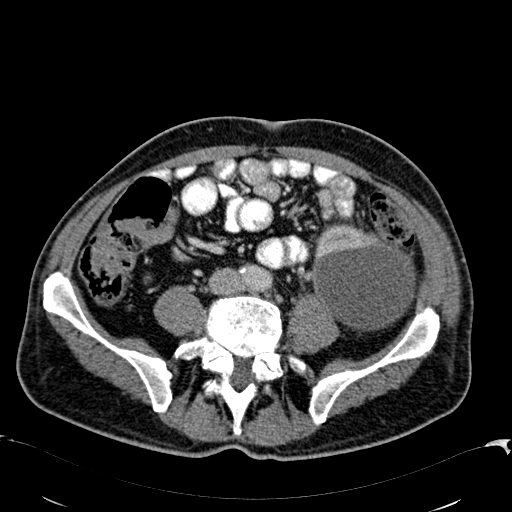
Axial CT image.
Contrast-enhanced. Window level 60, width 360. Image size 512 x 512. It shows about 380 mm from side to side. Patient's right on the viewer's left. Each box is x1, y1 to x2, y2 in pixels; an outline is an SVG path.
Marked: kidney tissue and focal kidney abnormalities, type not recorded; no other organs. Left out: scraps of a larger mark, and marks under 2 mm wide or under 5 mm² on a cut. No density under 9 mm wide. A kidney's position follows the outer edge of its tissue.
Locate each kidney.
The right kidney is not seen on this cut. Left kidney tissue: outline M332 227H350L376 239V242L366 245L354 246L351 248L337 249L318 257L317 251L320 238L326 230Z.
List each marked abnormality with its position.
Focal abnormality of the left kidney, 7.7 x 6.9 cm, outline M377 241L389 244L400 250L409 258L414 267V291L408 308L396 323L385 328L371 329L340 323L336 321L325 309L315 290L313 284V265L315 260L317 257L336 249L350 248L353 246L365 245Z; about 20 HU inside, hypodense to the adjacent parenchyma (105 HU).